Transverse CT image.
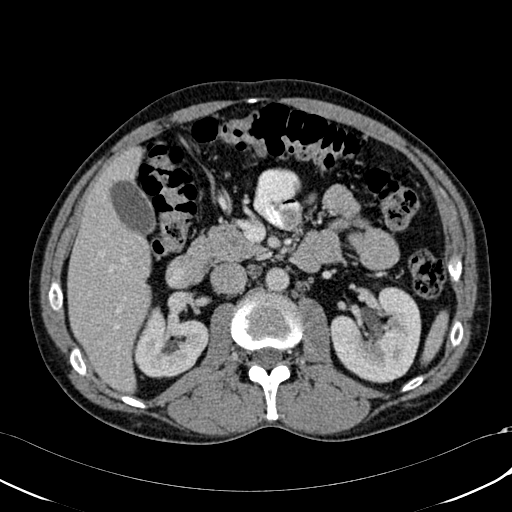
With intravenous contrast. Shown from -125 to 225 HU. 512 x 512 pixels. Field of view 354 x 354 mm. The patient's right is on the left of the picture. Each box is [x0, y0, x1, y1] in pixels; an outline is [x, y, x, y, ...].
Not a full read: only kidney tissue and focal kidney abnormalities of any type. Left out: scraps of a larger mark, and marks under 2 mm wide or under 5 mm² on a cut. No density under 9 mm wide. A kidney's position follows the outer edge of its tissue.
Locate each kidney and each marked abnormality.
Right kidney tissue: outline [155, 309, 160, 310, 160, 313, 162, 314, 168, 330, 166, 339, 160, 348, 163, 358, 176, 351, 179, 351, 182, 342, 185, 342, 187, 340, 187, 338, 184, 335, 182, 335, 182, 323, 197, 321, 206, 327, 206, 330, 209, 335, 208, 342, 200, 356, 197, 358, 196, 363, 191, 368, 178, 374, 177, 376, 159, 378, 151, 377, 145, 374, 136, 362, 135, 355, 141, 335, 144, 332, 149, 318]. Left kidney tissue: outline [392, 287, 403, 291, 417, 305, 420, 313, 420, 337, 417, 352, 412, 366, 401, 376, 396, 377, 392, 381, 380, 383, 357, 376, 344, 366, 335, 351, 333, 341, 331, 338, 331, 327, 333, 321, 342, 316, 353, 319, 355, 321, 356, 326, 358, 327, 359, 334, 365, 341, 376, 339, 381, 332, 387, 331, 393, 327, 391, 325, 393, 324, 391, 323, 392, 317, 382, 310, 379, 302, 380, 292, 384, 288], cut through its interpolar region.
No lesion is recorded in either kidney on this cut.